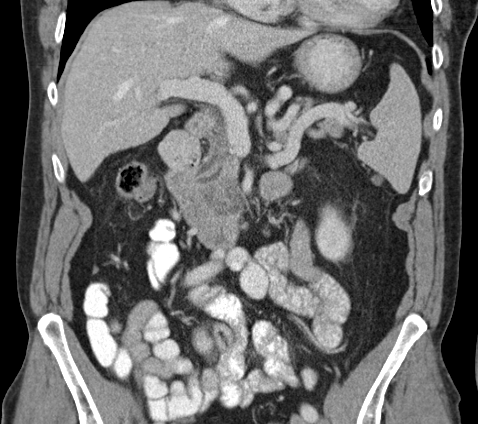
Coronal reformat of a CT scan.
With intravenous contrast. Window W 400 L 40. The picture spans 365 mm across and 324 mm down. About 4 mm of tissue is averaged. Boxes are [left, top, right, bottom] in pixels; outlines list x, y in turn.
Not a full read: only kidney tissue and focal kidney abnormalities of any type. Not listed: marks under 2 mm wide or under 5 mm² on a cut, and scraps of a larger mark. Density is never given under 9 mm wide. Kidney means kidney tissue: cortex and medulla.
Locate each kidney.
No right kidney on this image. Left kidney tissue: outline [328, 205, 335, 208, 341, 215, 350, 233, 351, 238, 350, 247, 345, 258, 337, 262, 325, 258, 319, 250, 316, 243, 316, 232, 320, 222, 320, 214, 323, 208].
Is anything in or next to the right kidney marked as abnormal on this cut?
No.
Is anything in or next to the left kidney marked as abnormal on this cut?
No. No focal abnormality is recorded in the left kidney on this cut.